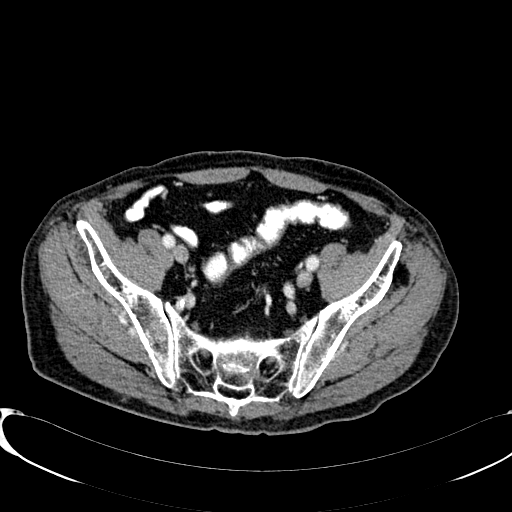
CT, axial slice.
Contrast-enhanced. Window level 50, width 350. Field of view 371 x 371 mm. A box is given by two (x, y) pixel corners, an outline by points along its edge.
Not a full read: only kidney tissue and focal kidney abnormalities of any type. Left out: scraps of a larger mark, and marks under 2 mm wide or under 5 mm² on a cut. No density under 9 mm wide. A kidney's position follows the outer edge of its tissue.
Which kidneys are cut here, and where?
This slice is about 12 cm below the level of the kidneys and shows no kidney.
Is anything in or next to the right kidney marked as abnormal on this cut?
No.
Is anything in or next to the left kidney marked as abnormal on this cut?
No.